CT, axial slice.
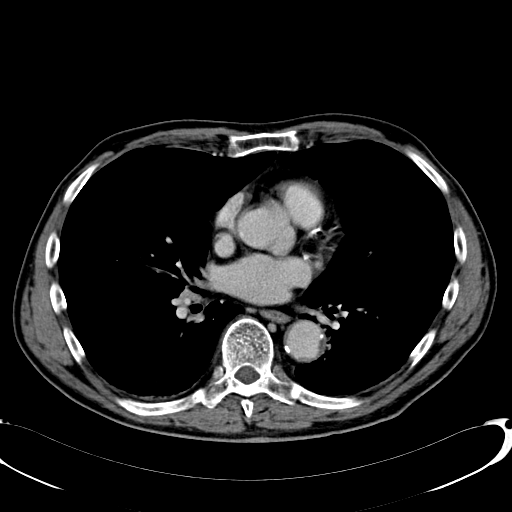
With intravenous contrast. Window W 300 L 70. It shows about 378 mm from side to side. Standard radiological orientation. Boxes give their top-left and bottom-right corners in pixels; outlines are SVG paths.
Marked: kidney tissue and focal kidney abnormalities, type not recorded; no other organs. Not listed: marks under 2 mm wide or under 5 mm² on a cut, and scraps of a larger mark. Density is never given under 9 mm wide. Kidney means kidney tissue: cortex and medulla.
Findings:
The slice lies above the level of the kidneys, by roughly 14 cm; no kidney tissue is cut.